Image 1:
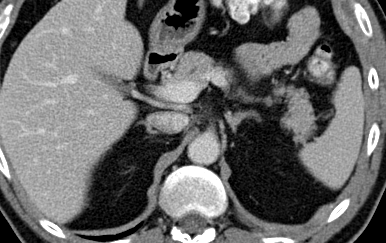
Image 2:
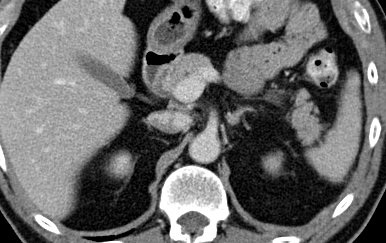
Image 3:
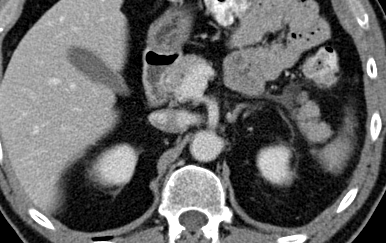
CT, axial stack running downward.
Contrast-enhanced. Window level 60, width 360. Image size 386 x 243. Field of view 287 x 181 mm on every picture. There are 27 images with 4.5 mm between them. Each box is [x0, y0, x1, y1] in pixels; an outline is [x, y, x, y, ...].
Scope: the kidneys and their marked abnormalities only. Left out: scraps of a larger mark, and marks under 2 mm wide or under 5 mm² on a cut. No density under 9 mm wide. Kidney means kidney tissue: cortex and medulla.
The left kidney comes into view on image 2. Right kidney: first seen on image 2. On image 2, right kidney [109, 153, 134, 176] and left kidney [261, 151, 286, 174]. Images 1 to 3: no focal lesion recorded.
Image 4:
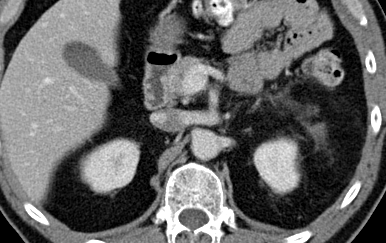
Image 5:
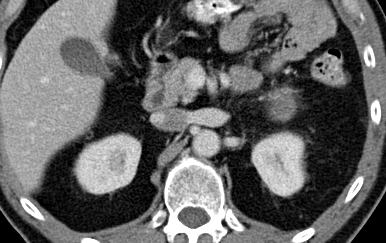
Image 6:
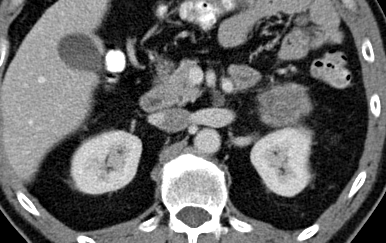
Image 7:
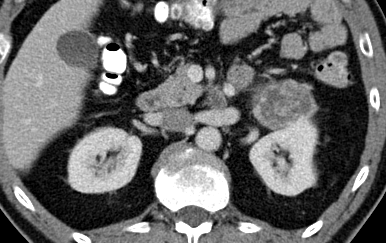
On image 5, right kidney [74, 132, 143, 197] and left kidney [250, 132, 307, 199]. A focal lesion on the left continues beyond image 7.
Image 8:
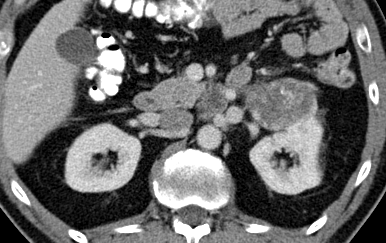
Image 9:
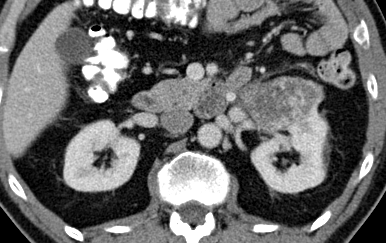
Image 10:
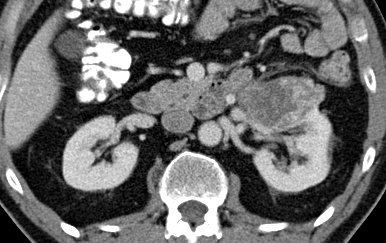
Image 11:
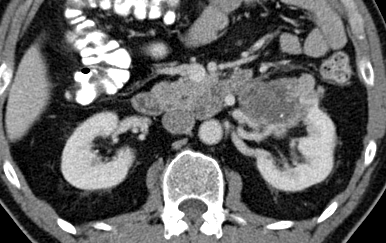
Image 9: right kidney [62, 118, 142, 194] and left kidney outline [317, 112, 319, 117, 327, 126, 327, 137, 325, 139, 323, 149, 324, 179, 312, 188, 303, 190, 302, 192, 298, 193, 282, 193, 274, 190, 266, 184, 254, 166, 252, 160, 253, 151, 263, 142, 266, 142, 268, 140, 280, 140, 281, 147, 277, 150, 278, 150, 274, 155, 274, 165, 280, 170, 286, 170, 293, 165, 299, 164, 302, 160, 302, 158, 293, 148, 289, 134, 284, 130, 287, 126, 289, 126, 292, 122, 304, 119, 313, 115]. The left kidney shows a focal lesion that goes on past image 11.
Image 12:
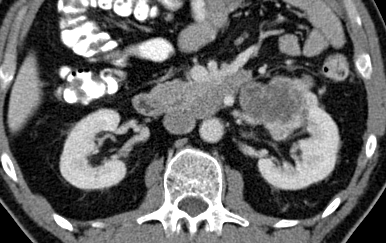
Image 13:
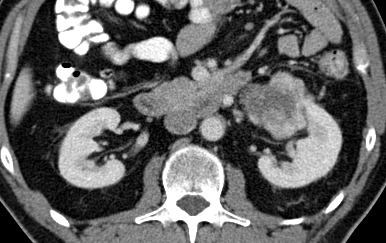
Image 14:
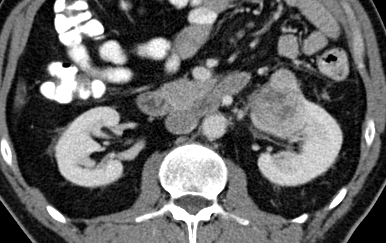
Image 14: right kidney [53, 105, 124, 188] and left kidney outline [305, 99, 323, 108, 335, 121, 339, 123, 343, 135, 341, 149, 337, 157, 327, 170, 316, 178, 295, 187, 284, 187, 276, 185, 267, 180, 259, 172, 258, 156, 261, 153, 270, 153, 279, 156, 285, 152, 289, 152, 290, 150, 297, 150, 299, 148, 303, 141, 302, 140, 287, 141, 285, 138, 292, 135, 303, 122, 307, 112]. The left kidney shows a focal lesion that goes on past image 14.
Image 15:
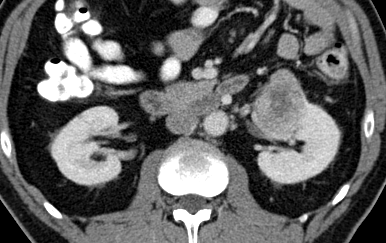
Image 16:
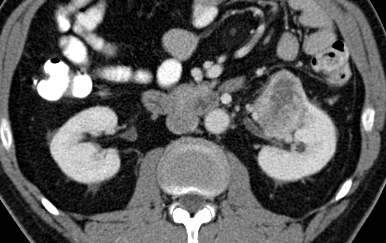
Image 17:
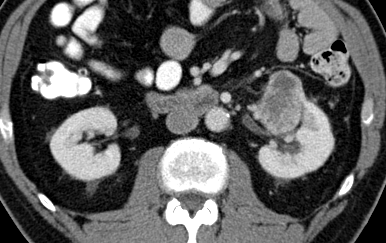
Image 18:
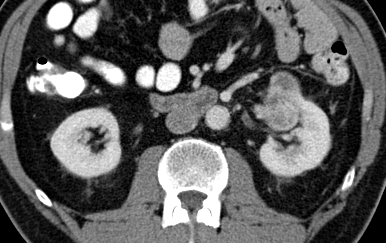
On image 17, right kidney [48, 106, 123, 183] and left kidney outline [305, 97, 312, 104, 321, 108, 330, 119, 331, 128, 333, 130, 335, 138, 335, 147, 333, 153, 318, 169, 304, 176, 298, 178, 283, 178, 271, 176, 265, 173, 260, 166, 258, 159, 259, 150, 263, 145, 270, 146, 273, 150, 278, 150, 283, 153, 298, 153, 301, 150, 302, 145, 297, 140, 297, 135, 294, 129, 300, 123]. The left kidney shows a focal lesion that goes on past image 18.
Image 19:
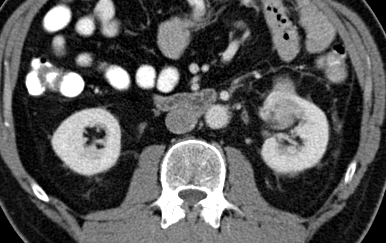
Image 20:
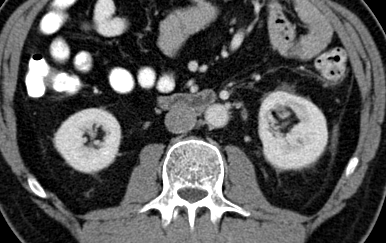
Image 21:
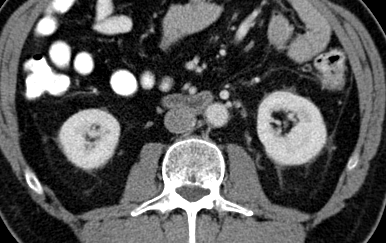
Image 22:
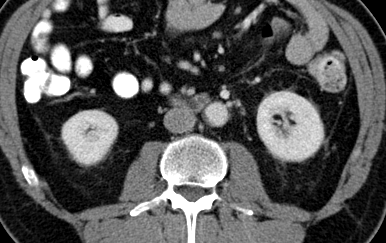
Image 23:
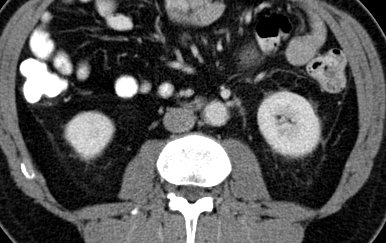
On image 21, right kidney [57, 107, 121, 172] and left kidney [255, 89, 328, 167]. The left kidney has a focal lesion of 63 x 47 mm, anterior part, from the lower third to the upper third, seen from image 5 to 20; on image 11 it is at outline [304, 74, 311, 74, 315, 78, 315, 90, 316, 92, 319, 88, 322, 89, 322, 93, 318, 99, 319, 103, 317, 107, 310, 112, 308, 118, 305, 121, 303, 121, 293, 128, 288, 127, 285, 130, 286, 136, 284, 138, 276, 139, 271, 130, 268, 130, 264, 133, 263, 128, 255, 126, 252, 121, 245, 117, 241, 112, 239, 97, 237, 95, 238, 90, 248, 80, 258, 79, 267, 83, 276, 78, 297, 79]; mean about 60 HU, darker than the nearby kidney tissue (about 150 HU).
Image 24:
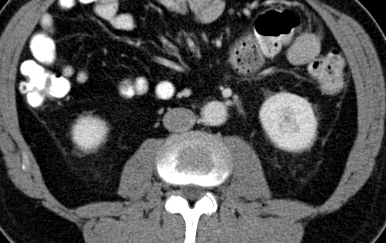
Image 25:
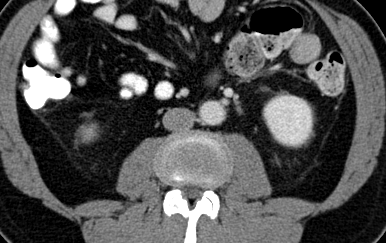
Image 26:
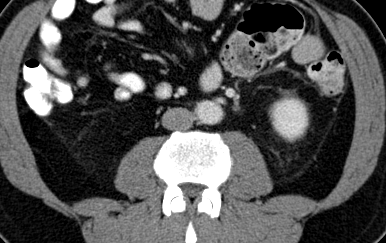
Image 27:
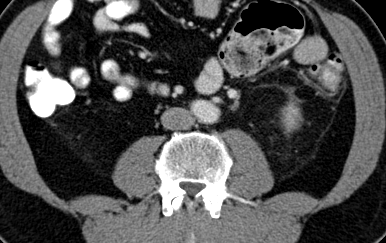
Image 26: left kidney [269, 98, 311, 141]. Images 24 to 27: no focal lesion recorded. The right kidney ends on image 25. Left kidney: last seen on image 27.
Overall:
The right kidney measures about 11.5 cm from pole to pole (tissue volume about 160 mL), with no marked focal lesions.
Left kidney: about 12.5 cm long, about 180 mL of kidney tissue, one marked focal lesion.